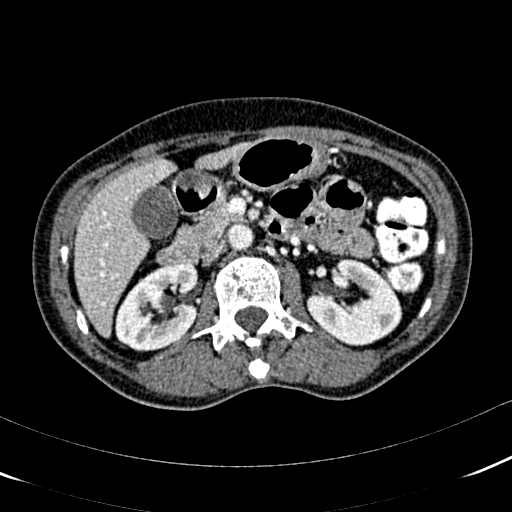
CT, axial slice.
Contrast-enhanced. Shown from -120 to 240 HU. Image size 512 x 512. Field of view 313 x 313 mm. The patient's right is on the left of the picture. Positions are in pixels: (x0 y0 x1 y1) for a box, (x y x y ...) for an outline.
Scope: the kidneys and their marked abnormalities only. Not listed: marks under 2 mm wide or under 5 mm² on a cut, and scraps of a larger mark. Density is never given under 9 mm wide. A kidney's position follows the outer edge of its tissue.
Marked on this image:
Right kidney tissue: outline (183 264 191 264 196 272 197 280 194 287 188 292 185 292 179 287 169 285 164 291 161 299 155 300 151 304 146 306 143 309 143 311 146 315 149 314 152 310 156 311 154 318 156 321 160 322 164 319 171 318 178 308 182 306 191 306 195 310 197 309 197 317 188 330 181 338 174 343 159 348 158 350 137 351 137 349 133 349 121 342 116 333 116 316 118 314 118 311 120 310 121 305 128 297 129 293 147 276 163 268 164 266); the slice crosses its interpolar region. Left kidney tissue: outline (342 260 357 260 358 262 365 263 367 267 370 267 372 270 375 270 379 275 383 276 386 282 388 283 389 287 396 294 401 304 402 318 396 329 393 332 390 332 388 335 385 335 381 339 372 342 371 344 345 344 341 340 337 339 333 334 330 334 329 331 324 329 320 324 317 324 316 320 312 317 311 312 309 311 308 299 314 294 324 294 325 296 329 296 330 298 334 299 336 303 342 304 343 306 347 306 348 308 357 306 362 301 370 297 370 295 366 293 364 290 362 290 359 286 352 285 349 283 348 280 346 280 339 274 337 263 341 262), at the level of its interpolar region.
[{"finding": "abnormality", "kidney": "right", "notes": "seen only at its margin on this cut", "location": "(162 294 176 310)"}]
No abnormality is recorded in the left kidney on this cut.